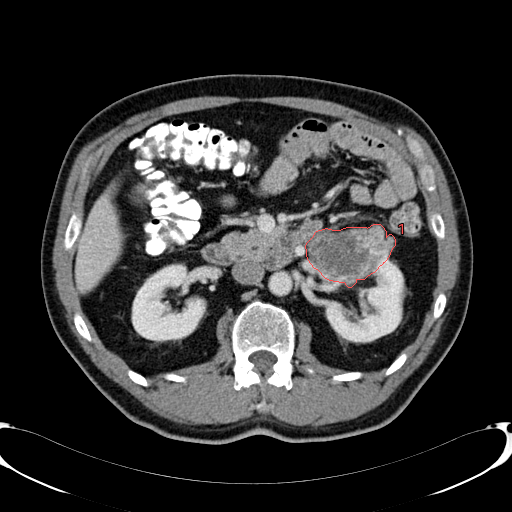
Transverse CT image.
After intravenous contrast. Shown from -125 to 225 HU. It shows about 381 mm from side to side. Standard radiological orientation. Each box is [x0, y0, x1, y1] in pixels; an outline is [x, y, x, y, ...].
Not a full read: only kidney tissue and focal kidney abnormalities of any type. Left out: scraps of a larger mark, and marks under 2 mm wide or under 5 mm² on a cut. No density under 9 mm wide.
The right renal parenchyma is at [129, 263, 208, 343], at the level of its interpolar region. Left kidney tissue: outline [386, 258, 401, 272, 404, 278, 404, 287, 402, 293, 402, 313, 399, 325, 392, 333, 380, 339, 370, 342, 352, 342, 342, 338, 333, 329, 326, 317, 327, 304, 330, 301, 340, 302, 343, 306, 344, 314, 352, 321, 357, 321, 364, 317, 369, 317, 373, 313, 373, 306, 368, 299, 367, 292, 370, 288, 374, 287, 377, 284, 376, 277, 374, 274, 371, 272, 374, 271].
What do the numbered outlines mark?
1. Lesion of the left kidney, anterior part, 65 mm, attenuation near 60 HU, darker than the nearby kidney tissue (about 150 HU).